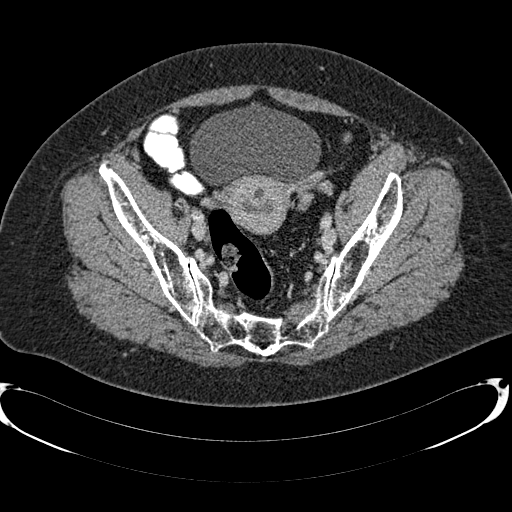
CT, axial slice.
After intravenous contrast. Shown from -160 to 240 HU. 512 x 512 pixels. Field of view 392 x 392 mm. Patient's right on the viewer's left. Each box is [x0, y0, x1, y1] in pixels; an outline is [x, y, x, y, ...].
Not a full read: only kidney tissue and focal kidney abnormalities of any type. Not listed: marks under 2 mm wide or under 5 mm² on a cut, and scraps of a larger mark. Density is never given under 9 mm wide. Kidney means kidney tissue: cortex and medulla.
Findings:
The slice lies below the level of the kidneys, by roughly 10 cm; no kidney tissue is cut.